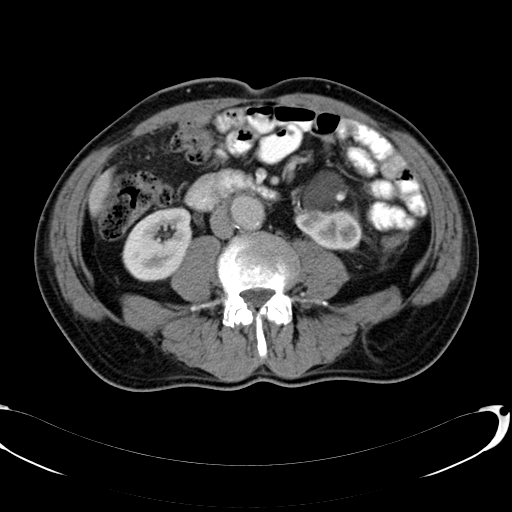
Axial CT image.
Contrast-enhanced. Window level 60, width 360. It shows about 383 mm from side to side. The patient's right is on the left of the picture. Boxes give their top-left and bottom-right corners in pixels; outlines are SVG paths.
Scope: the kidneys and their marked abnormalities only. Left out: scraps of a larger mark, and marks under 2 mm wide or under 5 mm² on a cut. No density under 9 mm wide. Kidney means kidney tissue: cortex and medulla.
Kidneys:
Right kidney x1=121 y1=206 x2=193 y2=283. Left kidney x1=294 y1=209 x2=363 y2=251.
No focal lesion is recorded in either kidney on this cut.